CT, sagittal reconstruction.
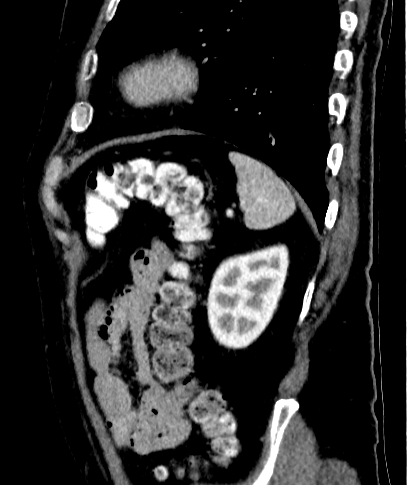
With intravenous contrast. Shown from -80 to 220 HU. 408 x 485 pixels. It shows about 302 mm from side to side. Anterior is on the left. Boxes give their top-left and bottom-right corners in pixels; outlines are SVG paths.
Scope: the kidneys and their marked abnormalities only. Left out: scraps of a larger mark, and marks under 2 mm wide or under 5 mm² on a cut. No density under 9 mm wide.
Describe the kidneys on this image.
The left renal parenchyma is at x1=205 y1=243 x2=291 y2=351.
No abnormality is recorded in the left kidney on this cut.